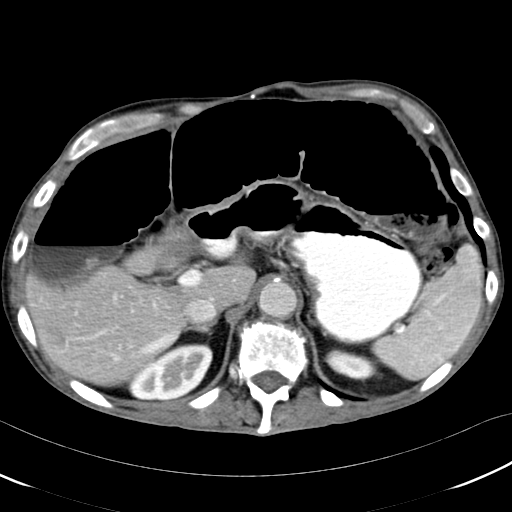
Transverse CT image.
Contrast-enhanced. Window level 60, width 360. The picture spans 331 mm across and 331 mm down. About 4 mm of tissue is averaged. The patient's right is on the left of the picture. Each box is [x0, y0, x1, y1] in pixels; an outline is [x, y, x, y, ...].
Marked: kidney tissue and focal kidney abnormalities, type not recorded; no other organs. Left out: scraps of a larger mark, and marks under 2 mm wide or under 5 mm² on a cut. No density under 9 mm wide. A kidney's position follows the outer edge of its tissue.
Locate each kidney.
Right kidney tissue: outline [180, 347, 206, 347, 210, 350, 212, 359, 210, 361, 210, 366, 208, 370, 205, 372, 205, 376, 202, 381, 189, 393, 179, 396, 176, 399, 141, 399, 140, 397, 136, 396, 133, 393, 132, 384, 138, 373, 164, 354, 172, 352]; the slice crosses its upper pole. Left kidney tissue: outline [332, 353, 344, 354, 359, 358, 367, 363, 370, 369, 368, 374, 364, 377, 354, 378, 347, 376, 339, 370, 336, 370, 330, 364, 329, 358], at the level of its upper pole.
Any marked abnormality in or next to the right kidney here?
No. No abnormality is recorded in the right kidney on this cut.
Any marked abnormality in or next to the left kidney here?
No. No abnormality is recorded in the left kidney on this cut.